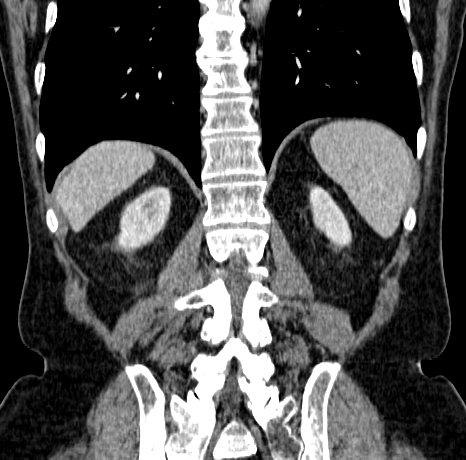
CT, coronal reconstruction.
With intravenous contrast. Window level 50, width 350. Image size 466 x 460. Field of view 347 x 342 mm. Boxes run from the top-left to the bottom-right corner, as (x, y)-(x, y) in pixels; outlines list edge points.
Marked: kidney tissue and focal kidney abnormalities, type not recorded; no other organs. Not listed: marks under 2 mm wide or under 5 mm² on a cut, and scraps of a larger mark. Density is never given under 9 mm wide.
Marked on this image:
Right kidney tissue: outline (156, 187) (166, 188) (170, 194) (170, 208) (168, 217) (163, 223) (163, 226) (159, 232) (155, 234) (148, 242) (146, 242) (142, 246) (138, 246) (133, 250) (127, 250) (120, 246) (118, 242) (118, 236) (122, 228) (121, 223) (123, 214) (126, 211) (126, 208) (139, 196). Left kidney tissue: outline (315, 187) (321, 188) (330, 196) (334, 203) (340, 208) (340, 210) (344, 214) (345, 219) (348, 222) (350, 230) (350, 241) (344, 246) (338, 246) (332, 242) (325, 231) (320, 230) (314, 222) (313, 211) (311, 209) (310, 203) (310, 194) (311, 190).
No focal abnormality is marked in either kidney on this image.